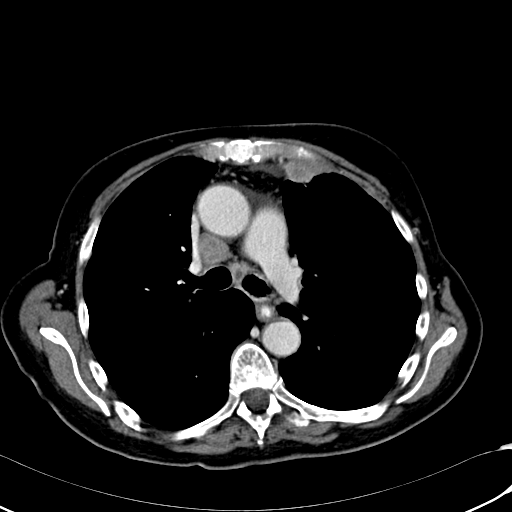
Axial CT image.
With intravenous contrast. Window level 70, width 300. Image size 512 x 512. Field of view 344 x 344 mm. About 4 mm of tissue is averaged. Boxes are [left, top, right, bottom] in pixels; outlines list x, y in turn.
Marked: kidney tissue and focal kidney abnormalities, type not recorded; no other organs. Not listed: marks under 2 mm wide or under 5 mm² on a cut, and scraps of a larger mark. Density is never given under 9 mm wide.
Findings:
This slice is about 14 cm above the level of the kidneys and shows no kidney.